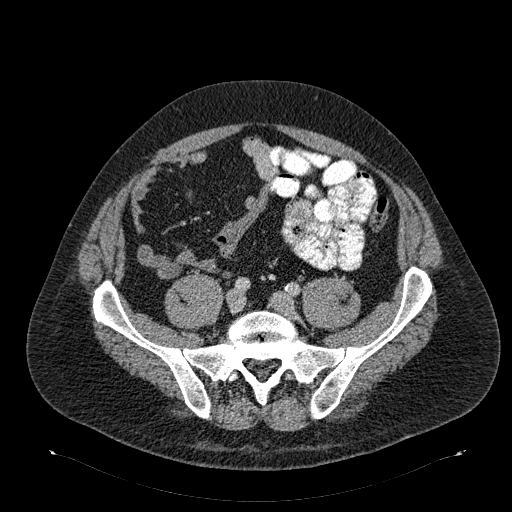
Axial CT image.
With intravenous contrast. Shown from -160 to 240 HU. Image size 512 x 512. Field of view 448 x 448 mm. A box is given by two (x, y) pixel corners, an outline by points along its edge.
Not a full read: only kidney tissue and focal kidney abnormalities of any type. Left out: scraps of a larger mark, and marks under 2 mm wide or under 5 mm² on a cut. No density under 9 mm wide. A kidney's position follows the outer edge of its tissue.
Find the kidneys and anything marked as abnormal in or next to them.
This slice is roughly 9 cm below the level of the kidneys and shows no kidney.